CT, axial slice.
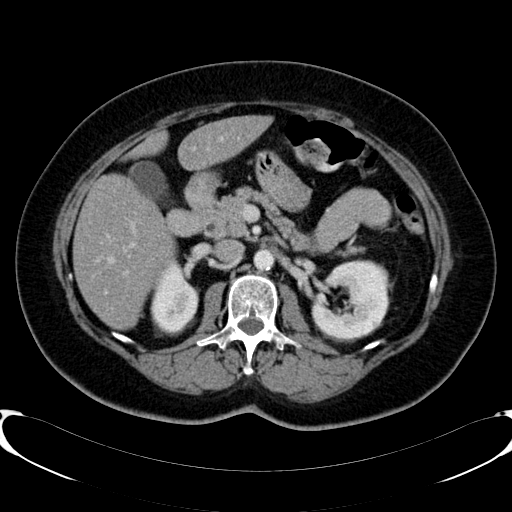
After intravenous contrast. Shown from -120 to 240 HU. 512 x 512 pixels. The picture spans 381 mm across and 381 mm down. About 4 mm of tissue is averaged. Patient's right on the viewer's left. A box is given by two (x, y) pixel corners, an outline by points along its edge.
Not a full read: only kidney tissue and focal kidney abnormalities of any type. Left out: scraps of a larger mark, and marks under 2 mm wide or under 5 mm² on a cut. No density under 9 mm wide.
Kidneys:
Right kidney tissue: (150, 261)-(200, 334). Left kidney tissue: (311, 260)-(390, 344).
9 by 7 mm focal abnormality of the right kidney, posterolateral part, at (152, 326)-(164, 339).